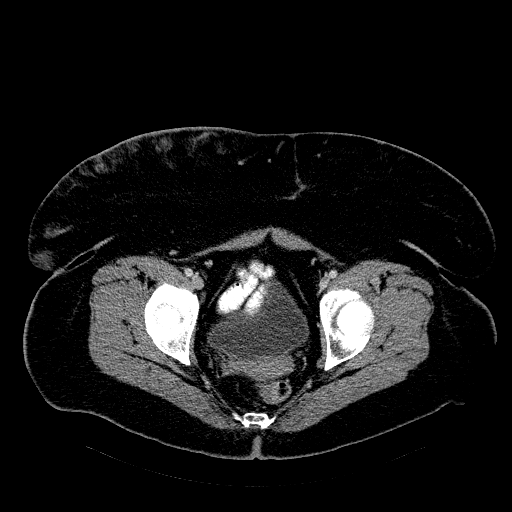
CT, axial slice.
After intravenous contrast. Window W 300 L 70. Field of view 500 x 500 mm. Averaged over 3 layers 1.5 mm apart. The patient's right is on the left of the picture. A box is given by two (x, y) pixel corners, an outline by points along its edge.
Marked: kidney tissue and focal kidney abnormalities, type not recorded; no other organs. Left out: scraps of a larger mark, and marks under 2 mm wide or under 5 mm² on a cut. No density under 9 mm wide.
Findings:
This slice is about 19 cm below the level of the kidneys and shows no kidney.